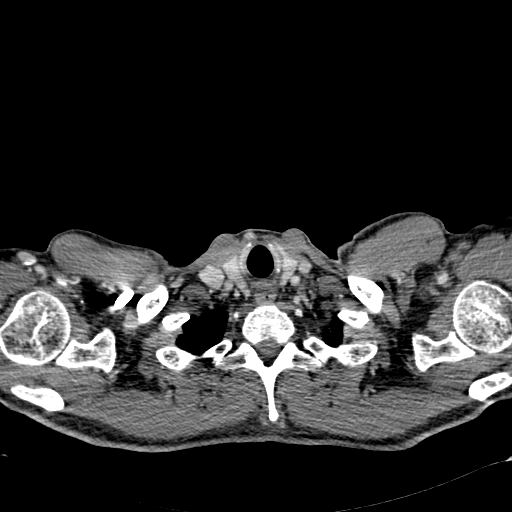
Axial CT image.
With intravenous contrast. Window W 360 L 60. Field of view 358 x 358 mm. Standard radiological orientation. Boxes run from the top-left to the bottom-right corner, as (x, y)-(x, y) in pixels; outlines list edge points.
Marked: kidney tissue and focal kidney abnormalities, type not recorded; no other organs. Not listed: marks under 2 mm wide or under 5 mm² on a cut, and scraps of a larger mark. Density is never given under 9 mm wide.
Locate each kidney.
No kidney is on this slice, which lies roughly 27 cm above the level of the kidney.
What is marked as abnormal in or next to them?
None.